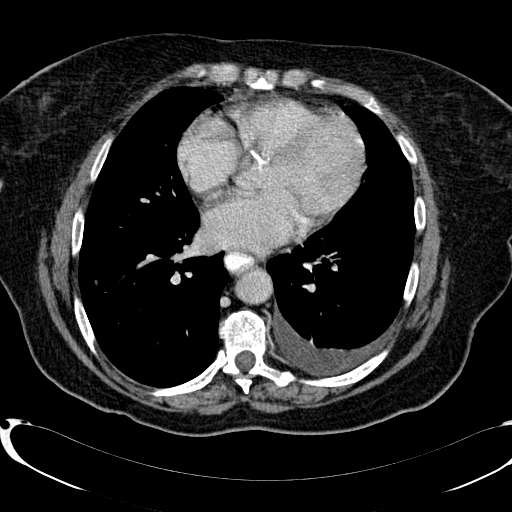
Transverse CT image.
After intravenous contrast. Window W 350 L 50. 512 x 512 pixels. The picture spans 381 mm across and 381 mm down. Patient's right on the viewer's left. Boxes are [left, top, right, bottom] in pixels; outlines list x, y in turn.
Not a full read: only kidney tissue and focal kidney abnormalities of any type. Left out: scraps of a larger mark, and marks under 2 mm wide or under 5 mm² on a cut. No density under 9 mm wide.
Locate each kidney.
This slice is roughly 9 cm above the level of the kidneys and shows no kidney.
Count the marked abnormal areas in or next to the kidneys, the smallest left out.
None.